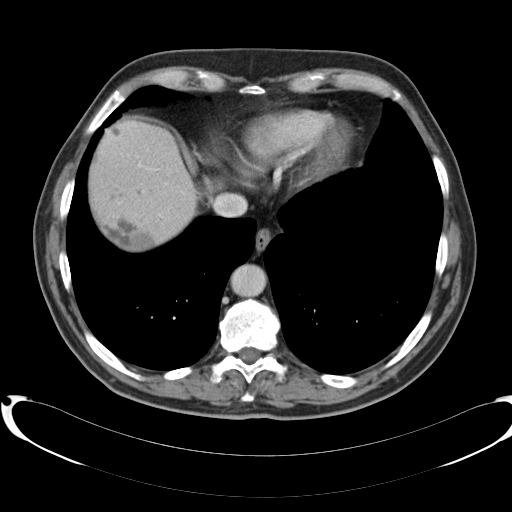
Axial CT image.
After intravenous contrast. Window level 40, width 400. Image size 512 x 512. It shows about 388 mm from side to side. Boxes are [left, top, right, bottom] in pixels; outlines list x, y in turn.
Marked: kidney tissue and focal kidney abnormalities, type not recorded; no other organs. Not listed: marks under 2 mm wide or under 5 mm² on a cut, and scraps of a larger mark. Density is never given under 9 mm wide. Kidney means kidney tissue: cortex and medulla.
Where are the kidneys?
No kidney is on this slice, which lies about 8 cm above the level of the kidneys.
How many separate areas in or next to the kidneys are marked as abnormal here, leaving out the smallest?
None.